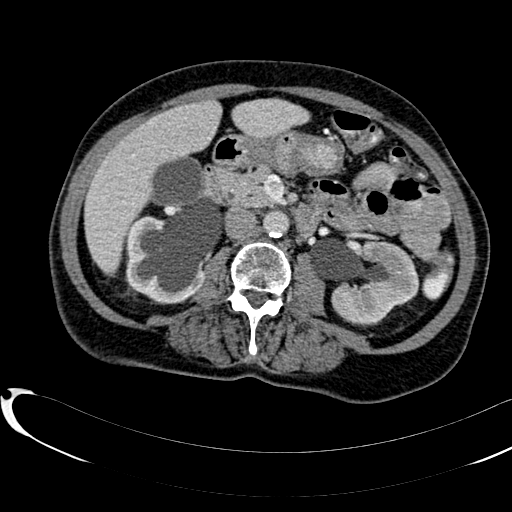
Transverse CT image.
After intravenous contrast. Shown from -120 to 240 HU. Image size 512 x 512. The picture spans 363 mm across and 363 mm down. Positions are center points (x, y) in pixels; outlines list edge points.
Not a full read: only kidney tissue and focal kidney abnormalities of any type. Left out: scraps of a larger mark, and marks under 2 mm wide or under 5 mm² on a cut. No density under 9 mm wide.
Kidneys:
Right kidney tissue: outline (142, 217) (151, 217) (160, 220) (162, 226) (158, 232) (150, 232) (143, 238) (142, 245) (151, 254) (150, 260) (145, 260) (141, 263) (138, 271) (138, 274) (140, 276) (158, 276) (162, 285) (168, 291) (175, 293) (177, 291) (181, 291) (187, 288) (191, 284) (198, 272) (201, 271) (204, 273) (204, 284) (202, 287) (199, 288) (193, 295) (187, 297) (181, 302) (163, 304) (149, 299) (139, 291) (135, 290) (128, 281) (126, 276) (126, 265) (128, 257) (127, 239) (133, 223). Left kidney tissue: outline (369, 241) (384, 241) (385, 243) (394, 244) (405, 251) (409, 255) (413, 264) (415, 265) (417, 278) (419, 279) (419, 289) (417, 290) (415, 298) (410, 300) (405, 305) (397, 306) (381, 323) (373, 324) (372, 326) (361, 326) (360, 324) (350, 323) (343, 319) (333, 309) (333, 306) (331, 305) (331, 295) (333, 294) (334, 289) (338, 288) (340, 285) (343, 284) (348, 284) (354, 288) (363, 288) (364, 286) (369, 285) (371, 282) (381, 281) (386, 277) (386, 272) (380, 265) (378, 265) (376, 262) (365, 260) (364, 245), cut through its mid portion.
No focal abnormality is marked in either kidney on this image.